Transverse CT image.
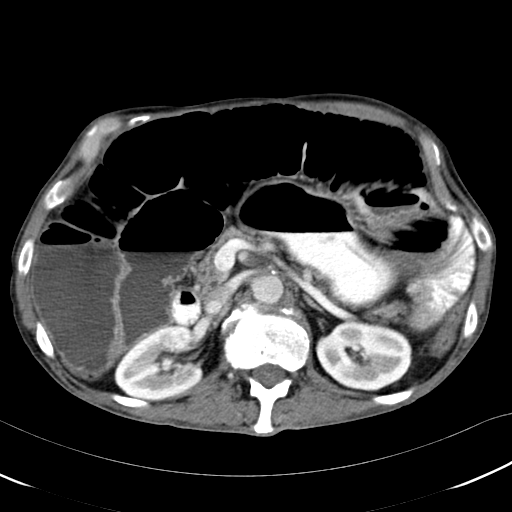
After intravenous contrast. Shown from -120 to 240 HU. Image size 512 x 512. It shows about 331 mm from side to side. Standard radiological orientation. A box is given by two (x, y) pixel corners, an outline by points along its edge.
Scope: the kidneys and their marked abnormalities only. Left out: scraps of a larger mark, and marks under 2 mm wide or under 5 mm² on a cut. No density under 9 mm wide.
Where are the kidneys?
Right kidney tissue: (113, 325)-(204, 401), cut through its mid portion. The left renal parenchyma is at (315, 321)-(413, 392); the slice crosses its mid portion.
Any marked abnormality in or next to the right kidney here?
No. The right kidney shows no marked focal lesion here.
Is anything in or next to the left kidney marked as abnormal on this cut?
No. The left kidney shows no marked focal lesion here.